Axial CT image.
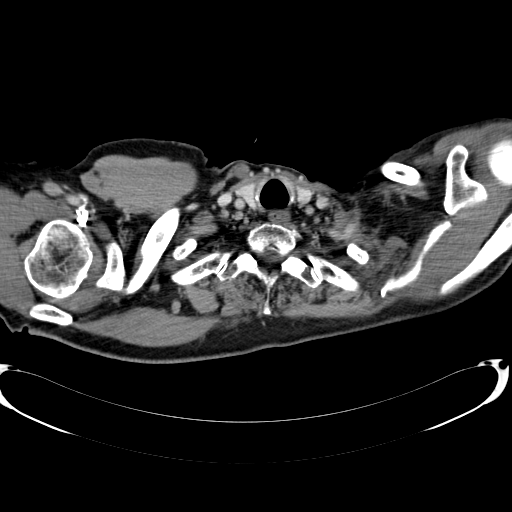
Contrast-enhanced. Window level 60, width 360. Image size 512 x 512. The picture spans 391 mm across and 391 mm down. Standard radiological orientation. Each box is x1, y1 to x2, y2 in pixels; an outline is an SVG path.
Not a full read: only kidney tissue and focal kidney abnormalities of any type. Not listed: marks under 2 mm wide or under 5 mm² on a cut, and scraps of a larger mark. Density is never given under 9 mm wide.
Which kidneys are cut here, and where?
This slice is about 30 cm above the level of the kidneys and shows no kidney.
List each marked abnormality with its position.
None.